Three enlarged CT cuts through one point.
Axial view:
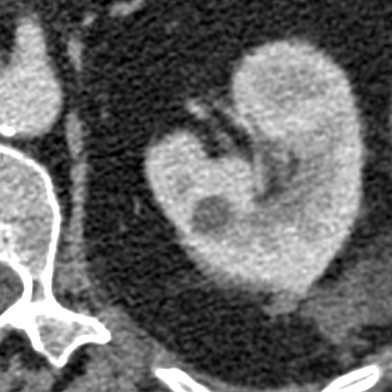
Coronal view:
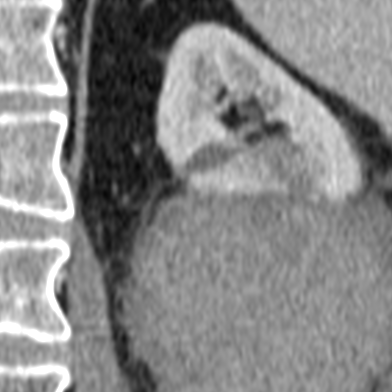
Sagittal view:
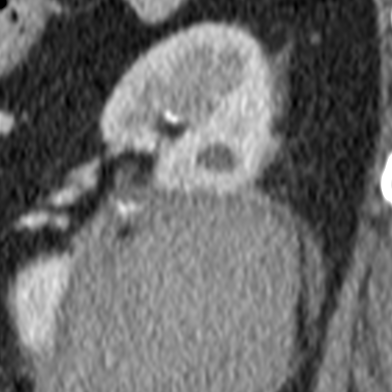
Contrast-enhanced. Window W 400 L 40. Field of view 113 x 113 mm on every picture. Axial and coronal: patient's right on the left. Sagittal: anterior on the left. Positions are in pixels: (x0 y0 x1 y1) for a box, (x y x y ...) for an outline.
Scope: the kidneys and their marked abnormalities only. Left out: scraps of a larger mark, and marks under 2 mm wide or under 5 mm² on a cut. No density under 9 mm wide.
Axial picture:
Left kidney tissue: outline (271 42 305 42 313 47 320 48 327 58 334 59 339 64 340 71 348 77 348 82 353 92 353 100 359 104 359 112 362 117 364 161 362 163 362 194 359 199 359 212 354 215 348 237 334 254 331 263 323 268 320 277 314 283 309 283 305 289 299 290 305 294 313 295 305 314 285 303 279 297 271 297 277 290 276 289 257 289 254 286 215 286 207 283 198 272 195 260 184 244 181 233 176 230 170 221 170 216 162 210 153 185 148 182 148 148 162 139 168 139 170 134 176 131 186 131 195 135 201 146 206 148 211 158 220 160 231 158 247 164 255 172 263 172 265 196 278 196 281 192 281 174 279 170 291 171 295 167 295 160 291 156 285 156 281 160 273 147 260 139 252 139 246 131 242 130 237 125 234 116 234 76 239 68 240 61 246 58 252 50).
Focal abnormality of the left kidney, posteromedial part, 13 x 11 mm, at (190 192 230 235); attenuation near 15 HU, close to water in density. Focal abnormality of the left kidney, outline (391 236 391 320 389 322 369 322 352 336 335 336 327 328 324 328 306 315 306 309 315 295 332 289 357 275); cut off by the picture's edge.
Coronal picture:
Left kidney tissue: outline (196 23 220 23 227 28 233 28 241 37 248 39 255 48 260 49 268 58 274 60 281 69 289 71 300 85 318 99 347 135 356 159 360 182 373 204 336 205 328 203 316 195 307 194 306 189 310 186 305 181 319 176 311 174 277 174 273 177 275 187 269 190 232 190 218 184 209 185 199 190 180 188 181 178 163 149 158 136 160 95 171 50 184 30).
Left renal focal abnormality, outline (276 174 313 174 319 177 308 179 305 182 310 188 299 192 317 195 332 204 382 205 391 210 391 391 378 391 378 387 375 384 370 384 365 391 159 391 151 365 142 358 136 350 137 344 126 334 132 327 126 320 126 288 131 278 131 264 138 238 150 229 159 218 167 202 178 190 198 190 212 184 223 185 234 190 267 190 275 186 273 176); cut off by the picture's edge. 16 x 9 mm focal abnormality of the left kidney, medial part, at (183 140 237 176).
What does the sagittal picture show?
Left kidney tissue: in two parts, outline (69 254 74 256 72 272 69 282 65 286 66 292 57 297 61 307 54 313 51 321 50 344 43 349 37 364 34 367 29 367 27 348 16 321 17 280 35 263 46 259 62 260) and outline (201 23 235 23 247 29 263 51 269 67 273 83 273 112 270 134 276 141 281 157 268 165 246 190 224 190 213 185 198 185 190 190 154 189 152 187 154 183 153 158 149 153 138 148 129 148 121 143 106 143 102 141 103 113 117 86 125 77 133 62 140 59 148 50 154 48 162 39 170 38 184 28 193 28).
Left renal focal abnormality, outline (201 184 215 185 227 190 243 190 256 185 281 205 287 207 285 217 294 235 294 250 297 259 294 330 295 349 298 355 297 365 286 380 275 391 31 391 31 369 38 361 43 348 49 343 50 322 54 312 60 307 60 302 57 296 66 291 65 285 69 280 73 258 76 255 72 249 84 241 93 239 82 234 103 207 112 200 144 187 161 190 187 190); cut off by the picture's edge. Focal abnormality of the left kidney, 11 x 8 mm, at (195 141 237 171).
Axial (190 192 230 235), coronal (183 140 237 176) and sagittal (195 141 237 171) show the same focal abnormality: left kidney, 14 mm wide, 11 mm deep and 9 mm tall on these cuts.